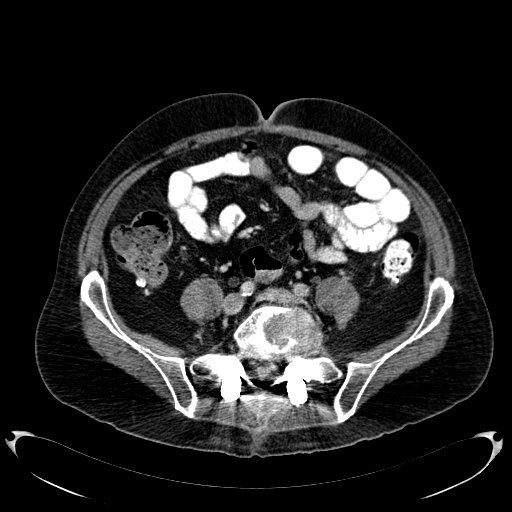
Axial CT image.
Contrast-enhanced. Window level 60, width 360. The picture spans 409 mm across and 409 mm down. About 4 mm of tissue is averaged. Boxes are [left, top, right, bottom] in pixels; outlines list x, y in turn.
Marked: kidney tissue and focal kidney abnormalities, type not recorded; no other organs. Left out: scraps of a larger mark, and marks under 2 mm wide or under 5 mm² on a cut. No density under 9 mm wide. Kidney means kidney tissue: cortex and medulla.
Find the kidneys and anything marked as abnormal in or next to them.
This slice is roughly 6 cm below the level of the kidneys and shows no kidney.